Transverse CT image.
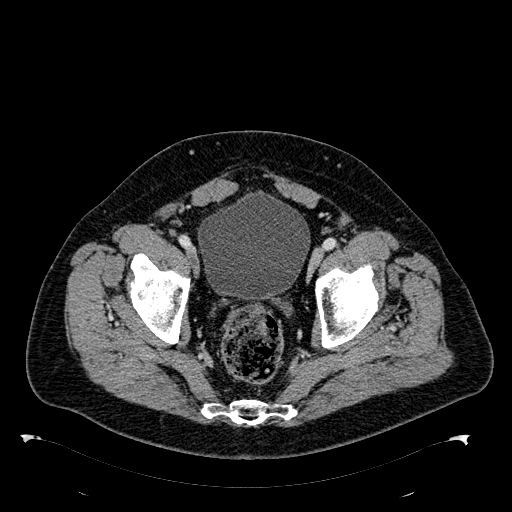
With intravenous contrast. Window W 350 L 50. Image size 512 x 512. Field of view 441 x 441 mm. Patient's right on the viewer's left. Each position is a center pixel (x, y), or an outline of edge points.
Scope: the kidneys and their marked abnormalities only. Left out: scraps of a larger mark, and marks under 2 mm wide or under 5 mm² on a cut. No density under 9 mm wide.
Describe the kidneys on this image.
This slice is about 15 cm below the level of the kidneys and shows no kidney.